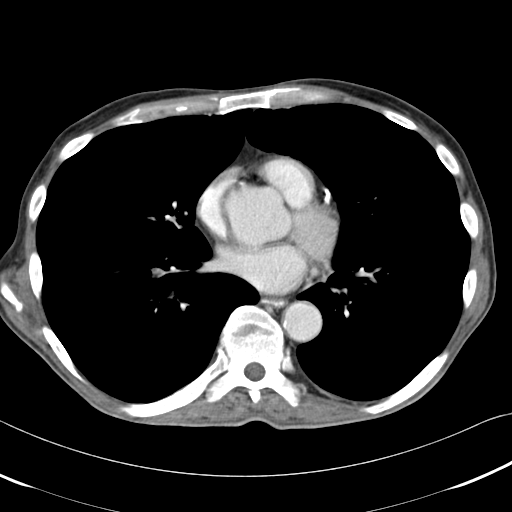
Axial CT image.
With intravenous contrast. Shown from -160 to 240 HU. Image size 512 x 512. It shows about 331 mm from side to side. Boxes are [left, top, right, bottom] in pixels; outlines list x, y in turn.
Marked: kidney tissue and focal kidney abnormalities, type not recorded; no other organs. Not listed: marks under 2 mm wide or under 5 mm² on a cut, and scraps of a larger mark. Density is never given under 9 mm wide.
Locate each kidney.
No kidney is on this slice, which lies roughly 8 cm above the level of the kidneys.
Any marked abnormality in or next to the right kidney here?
No.
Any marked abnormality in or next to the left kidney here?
No.